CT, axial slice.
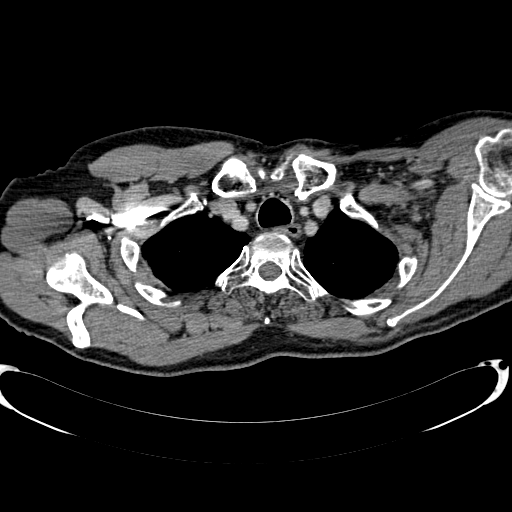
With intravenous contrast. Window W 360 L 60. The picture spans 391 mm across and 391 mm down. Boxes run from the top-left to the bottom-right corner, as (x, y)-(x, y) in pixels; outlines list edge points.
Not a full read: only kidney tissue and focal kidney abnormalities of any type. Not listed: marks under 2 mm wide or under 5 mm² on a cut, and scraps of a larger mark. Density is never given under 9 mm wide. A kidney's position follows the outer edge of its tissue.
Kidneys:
This slice is roughly 27 cm above the level of the kidneys and shows no kidney.